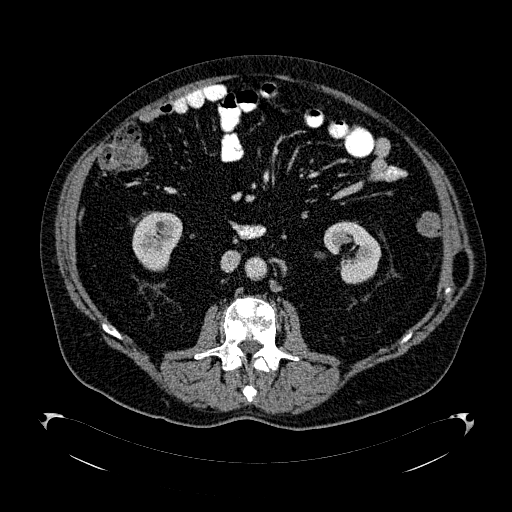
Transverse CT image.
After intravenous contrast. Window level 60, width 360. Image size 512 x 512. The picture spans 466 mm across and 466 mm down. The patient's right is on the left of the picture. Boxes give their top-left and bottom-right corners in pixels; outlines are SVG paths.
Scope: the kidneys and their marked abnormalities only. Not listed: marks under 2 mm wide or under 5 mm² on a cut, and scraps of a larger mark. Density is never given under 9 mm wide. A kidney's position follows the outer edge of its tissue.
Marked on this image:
Right kidney tissue: x1=131 y1=211 x2=184 y2=273. Left kidney x1=322 y1=220 x2=383 y2=285.
- 9 mm lesion of the right kidney, anterior part, at x1=155 y1=220 x2=166 y2=231.
No lesion is recorded in the left kidney on this cut.